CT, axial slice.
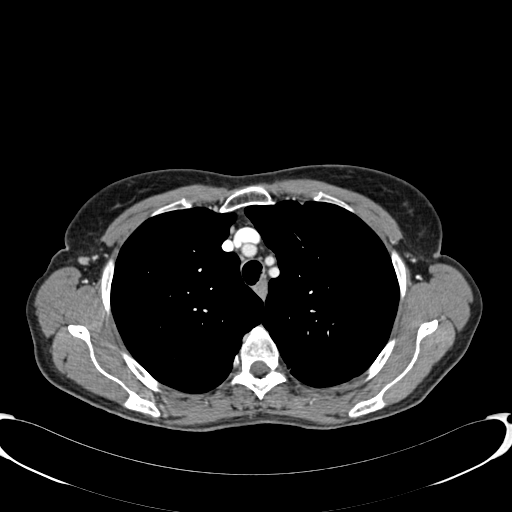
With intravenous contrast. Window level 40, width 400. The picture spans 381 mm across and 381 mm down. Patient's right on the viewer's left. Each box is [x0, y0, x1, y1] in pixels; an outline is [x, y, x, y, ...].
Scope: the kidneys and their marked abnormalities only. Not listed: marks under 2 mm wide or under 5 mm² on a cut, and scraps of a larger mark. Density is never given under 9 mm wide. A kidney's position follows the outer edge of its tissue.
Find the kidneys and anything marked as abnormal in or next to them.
No kidney is on this slice, which lies roughly 21 cm above the level of the kidneys.